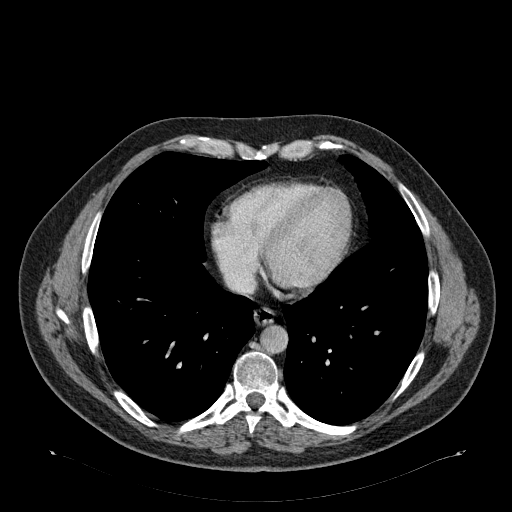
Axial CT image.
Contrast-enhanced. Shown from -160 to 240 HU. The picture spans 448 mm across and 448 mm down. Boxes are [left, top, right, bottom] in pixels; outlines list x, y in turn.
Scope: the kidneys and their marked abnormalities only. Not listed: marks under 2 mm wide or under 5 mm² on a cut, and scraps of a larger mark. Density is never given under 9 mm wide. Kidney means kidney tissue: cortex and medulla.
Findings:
The slice lies above the level of the kidneys, by about 9 cm; no kidney tissue is cut.